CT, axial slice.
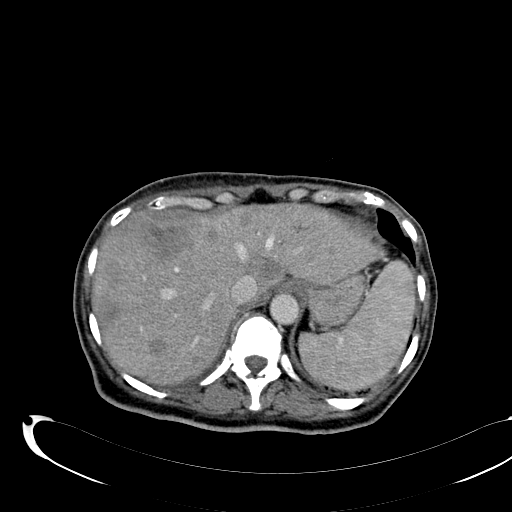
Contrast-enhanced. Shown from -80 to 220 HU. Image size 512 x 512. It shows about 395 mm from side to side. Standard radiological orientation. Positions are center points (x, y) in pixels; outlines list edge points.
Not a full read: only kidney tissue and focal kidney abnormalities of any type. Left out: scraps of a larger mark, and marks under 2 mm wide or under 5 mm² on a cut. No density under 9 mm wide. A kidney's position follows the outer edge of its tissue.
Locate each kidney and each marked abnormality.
The slice lies above the level of the kidneys, by less than 3 cm; no kidney tissue is cut.